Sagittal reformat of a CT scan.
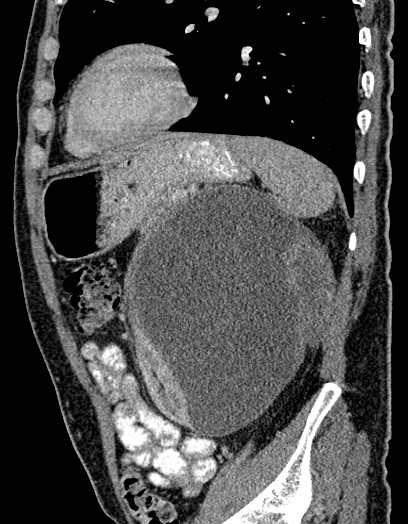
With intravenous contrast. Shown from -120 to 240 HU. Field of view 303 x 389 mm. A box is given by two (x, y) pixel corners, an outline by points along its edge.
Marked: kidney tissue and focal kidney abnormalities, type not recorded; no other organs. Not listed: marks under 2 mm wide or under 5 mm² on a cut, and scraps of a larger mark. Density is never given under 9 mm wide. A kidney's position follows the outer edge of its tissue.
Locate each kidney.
Left kidney tissue: in two parts, outline (124, 299) (126, 303) (138, 315) (138, 326) (140, 330) (146, 337) (150, 345) (162, 356) (165, 364) (171, 371) (172, 377) (176, 380) (174, 383) (179, 386) (178, 389) (181, 391) (180, 394) (186, 404) (186, 413) (188, 415) (187, 419) (191, 424) (191, 428) (186, 428) (168, 417) (160, 410) (152, 399) (142, 372) (139, 353) (132, 335) (132, 330) (129, 327) (124, 313) and outline (292, 221) (306, 230) (327, 250) (330, 272) (334, 278) (334, 297) (331, 309) (311, 342) (295, 374) (294, 369) (297, 365) (298, 356) (303, 348) (303, 345) (296, 338) (299, 327) (300, 316) (296, 304) (296, 296) (287, 279) (285, 266) (285, 259) (294, 244) (292, 237) (294, 226).
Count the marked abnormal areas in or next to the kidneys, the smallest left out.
One.
- 188 x 137 mm abnormality of the left kidney, outline (218, 185) (244, 186) (246, 188) (259, 191) (269, 196) (274, 200) (273, 205) (279, 211) (288, 216) (294, 224) (294, 231) (292, 235) (294, 245) (285, 261) (285, 265) (287, 277) (296, 294) (296, 303) (300, 314) (299, 328) (296, 336) (303, 343) (304, 347) (298, 358) (298, 363) (294, 371) (293, 378) (270, 406) (259, 417) (252, 423) (240, 428) (238, 431) (235, 431) (222, 437) (210, 437) (191, 430) (191, 426) (186, 419) (187, 414) (185, 403) (180, 396) (178, 386) (174, 384) (176, 381) (172, 378) (170, 370) (165, 365) (162, 358) (150, 346) (140, 331) (138, 327) (138, 316) (127, 306) (123, 293) (131, 260) (140, 243) (153, 230) (162, 210) (168, 205) (191, 194) (210, 186); about 15 HU inside, darker than the nearby kidney tissue (about 55 HU).